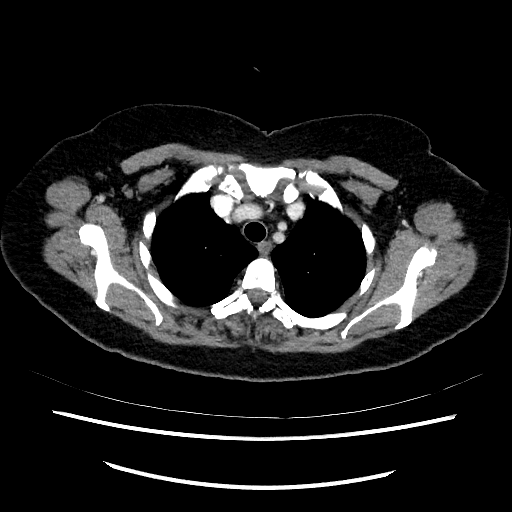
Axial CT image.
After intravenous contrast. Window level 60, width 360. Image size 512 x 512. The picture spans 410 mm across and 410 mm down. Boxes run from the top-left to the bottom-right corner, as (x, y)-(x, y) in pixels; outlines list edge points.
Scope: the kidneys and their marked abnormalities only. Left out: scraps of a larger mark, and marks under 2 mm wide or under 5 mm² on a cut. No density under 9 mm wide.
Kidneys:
This slice is about 21 cm above the level of the kidneys and shows no kidney.